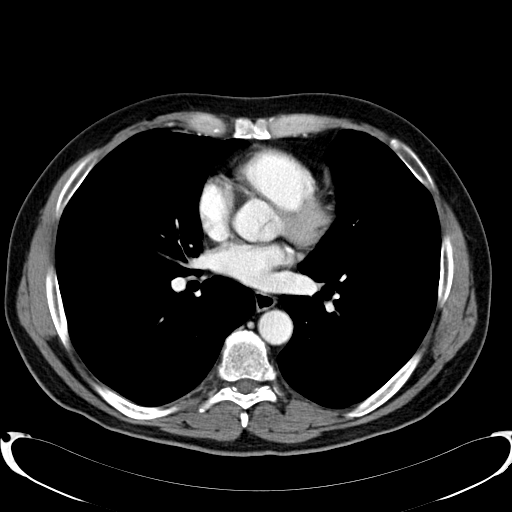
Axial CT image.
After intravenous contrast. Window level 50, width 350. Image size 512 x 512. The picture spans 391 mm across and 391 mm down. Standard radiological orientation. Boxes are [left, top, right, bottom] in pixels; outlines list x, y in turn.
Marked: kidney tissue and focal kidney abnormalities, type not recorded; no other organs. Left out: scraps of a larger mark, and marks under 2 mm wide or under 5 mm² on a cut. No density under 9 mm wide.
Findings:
The slice lies above the level of the kidney, by about 15 cm; no kidney tissue is cut.